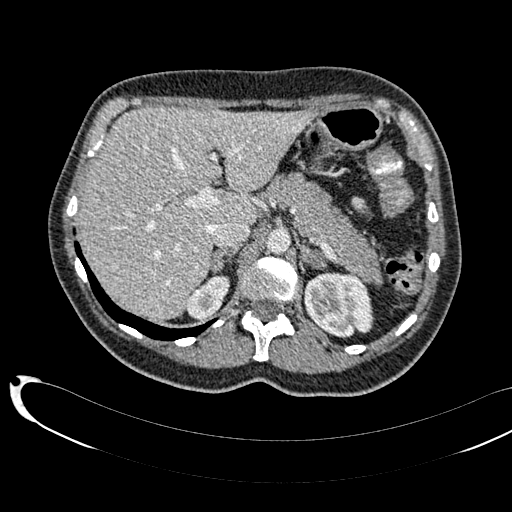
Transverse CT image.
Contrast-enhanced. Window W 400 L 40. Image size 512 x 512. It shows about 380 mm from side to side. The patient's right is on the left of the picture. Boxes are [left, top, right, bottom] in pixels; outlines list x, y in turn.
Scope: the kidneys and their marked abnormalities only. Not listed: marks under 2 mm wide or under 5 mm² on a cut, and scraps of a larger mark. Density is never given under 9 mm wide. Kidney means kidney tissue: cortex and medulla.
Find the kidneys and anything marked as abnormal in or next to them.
The right renal parenchyma is at [186, 275, 231, 320], at the level of its upper third. Left kidney [303, 273, 373, 339], at the level of its upper third.
No lesion is recorded in either kidney on this cut.